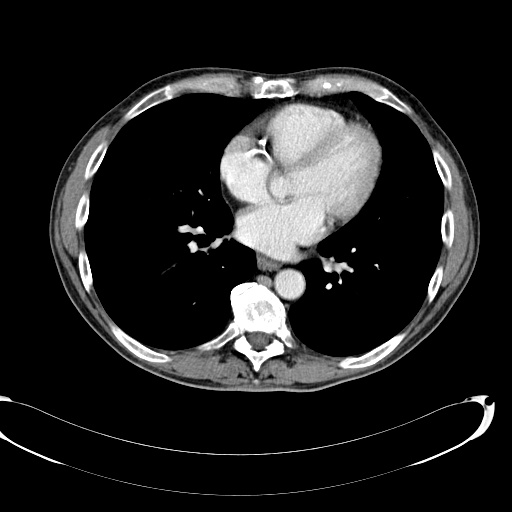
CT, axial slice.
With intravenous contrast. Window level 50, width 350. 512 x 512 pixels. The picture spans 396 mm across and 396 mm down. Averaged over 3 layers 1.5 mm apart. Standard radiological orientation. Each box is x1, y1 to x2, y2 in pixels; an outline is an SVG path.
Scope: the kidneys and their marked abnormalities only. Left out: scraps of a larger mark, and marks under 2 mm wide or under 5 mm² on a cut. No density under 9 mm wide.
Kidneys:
No kidney is on this slice, which lies about 9 cm above the level of the kidney.